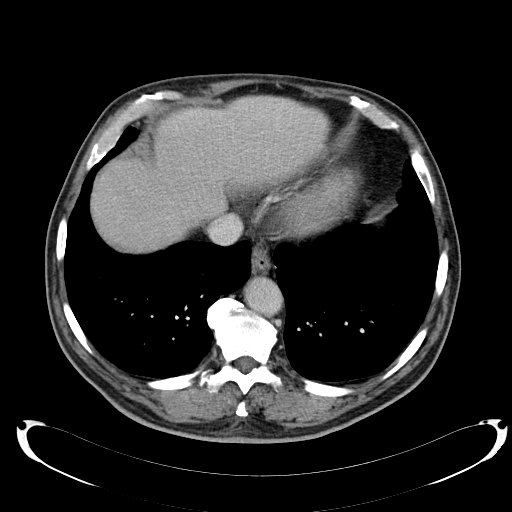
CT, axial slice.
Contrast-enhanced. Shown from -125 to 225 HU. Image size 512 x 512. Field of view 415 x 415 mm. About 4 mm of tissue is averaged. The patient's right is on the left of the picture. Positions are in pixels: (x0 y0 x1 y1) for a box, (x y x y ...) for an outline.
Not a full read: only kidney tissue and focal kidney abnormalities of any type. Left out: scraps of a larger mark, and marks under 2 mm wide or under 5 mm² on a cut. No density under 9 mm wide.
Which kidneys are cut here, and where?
This slice is about 8 cm above the level of the kidneys and shows no kidney.
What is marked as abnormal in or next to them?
None.